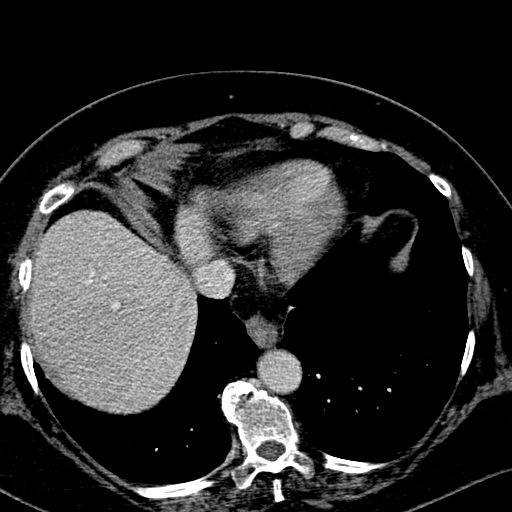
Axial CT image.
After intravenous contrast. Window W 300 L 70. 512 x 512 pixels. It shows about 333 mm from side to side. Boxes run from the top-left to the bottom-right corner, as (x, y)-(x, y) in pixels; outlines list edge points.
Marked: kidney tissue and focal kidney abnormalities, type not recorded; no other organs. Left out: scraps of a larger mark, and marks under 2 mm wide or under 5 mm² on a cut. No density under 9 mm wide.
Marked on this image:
The slice lies above the level of the kidneys, by roughly 6 cm; no kidney tissue is cut.